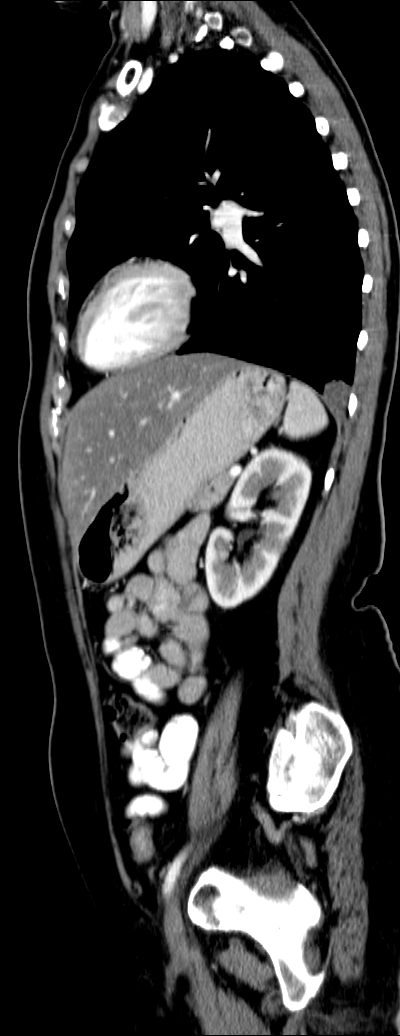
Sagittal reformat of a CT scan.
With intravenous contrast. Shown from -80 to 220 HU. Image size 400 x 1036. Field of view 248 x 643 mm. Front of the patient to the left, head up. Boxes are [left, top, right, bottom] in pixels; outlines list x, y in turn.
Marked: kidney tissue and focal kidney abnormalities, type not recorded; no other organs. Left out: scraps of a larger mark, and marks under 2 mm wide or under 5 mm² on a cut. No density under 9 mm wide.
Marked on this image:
Left kidney tissue: outline [271, 450, 287, 452, 306, 463, 312, 474, 312, 482, 309, 488, 308, 496, 292, 535, 290, 537, 283, 536, 276, 539, 272, 545, 273, 548, 269, 551, 273, 554, 277, 554, 280, 556, 268, 581, 251, 598, 245, 600, 233, 608, 224, 608, 214, 603, 207, 587, 205, 575, 205, 551, 207, 549, 207, 544, 212, 532, 230, 531, 233, 534, 233, 539, 230, 544, 231, 549, 228, 552, 225, 559, 226, 561, 231, 565, 241, 565, 251, 558, 255, 551, 257, 541, 264, 527, 262, 513, 278, 505, 276, 495, 273, 489, 275, 486, 273, 484, 268, 484, 259, 493, 257, 502, 251, 509, 250, 513, 231, 514, 227, 507, 237, 481, 251, 459, 263, 452].
1.6 x 1.0 cm lesion of the left kidney, posterior interpolar region, at [268, 534, 291, 556]; average density 100 HU, close to the kidney tissue beside it (about 100 HU).